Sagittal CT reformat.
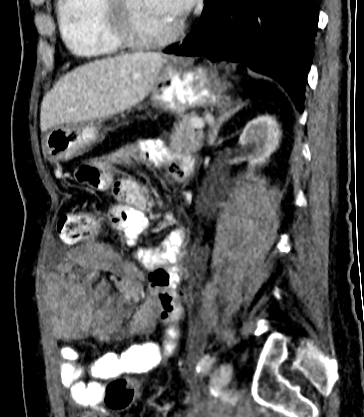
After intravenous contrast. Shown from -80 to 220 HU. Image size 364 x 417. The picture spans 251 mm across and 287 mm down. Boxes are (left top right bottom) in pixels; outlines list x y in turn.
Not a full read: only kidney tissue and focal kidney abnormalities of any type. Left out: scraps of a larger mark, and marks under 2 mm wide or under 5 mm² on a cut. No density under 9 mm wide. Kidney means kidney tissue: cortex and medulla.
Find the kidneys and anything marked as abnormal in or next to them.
Left kidney (237 114 282 168).
No abnormality is recorded in the left kidney on this cut.